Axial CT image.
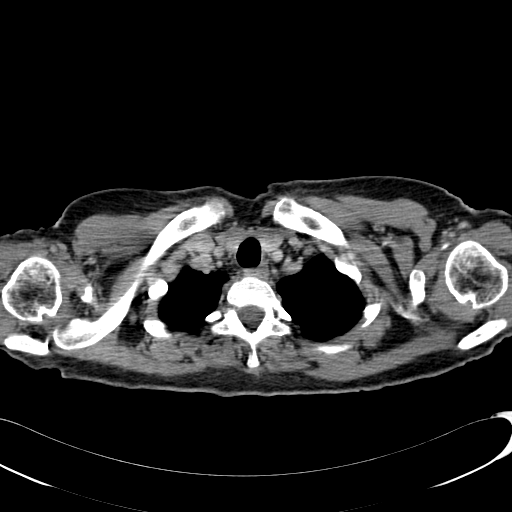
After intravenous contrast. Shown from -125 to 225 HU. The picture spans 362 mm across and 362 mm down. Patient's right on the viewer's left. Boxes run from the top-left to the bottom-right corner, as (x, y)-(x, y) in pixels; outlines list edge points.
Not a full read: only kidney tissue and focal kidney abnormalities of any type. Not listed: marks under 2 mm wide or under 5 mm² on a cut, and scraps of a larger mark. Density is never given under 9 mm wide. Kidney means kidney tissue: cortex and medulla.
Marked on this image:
The slice lies above the level of the kidneys, by about 21 cm; no kidney tissue is cut.